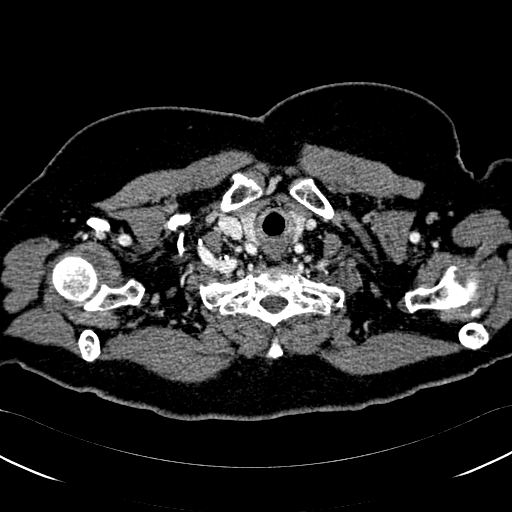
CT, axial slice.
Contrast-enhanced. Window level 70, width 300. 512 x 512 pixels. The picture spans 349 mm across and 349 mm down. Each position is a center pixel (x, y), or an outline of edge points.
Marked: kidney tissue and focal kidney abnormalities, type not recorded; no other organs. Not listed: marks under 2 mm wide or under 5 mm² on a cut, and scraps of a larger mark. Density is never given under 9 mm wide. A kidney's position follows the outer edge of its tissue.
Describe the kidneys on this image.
This slice is roughly 21 cm above the level of the kidneys and shows no kidney.